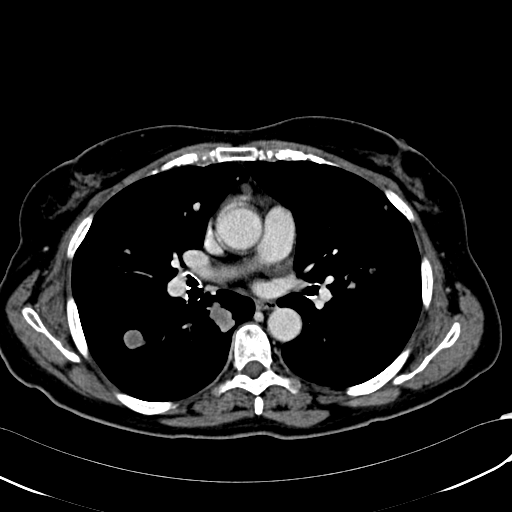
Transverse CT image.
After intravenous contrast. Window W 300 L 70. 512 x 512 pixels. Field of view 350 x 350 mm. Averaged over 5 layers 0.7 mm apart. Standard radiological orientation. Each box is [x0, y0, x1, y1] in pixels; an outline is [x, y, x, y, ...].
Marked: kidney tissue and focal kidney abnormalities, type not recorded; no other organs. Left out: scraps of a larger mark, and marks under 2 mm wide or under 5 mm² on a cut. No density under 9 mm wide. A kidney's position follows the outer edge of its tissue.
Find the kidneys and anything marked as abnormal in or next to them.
No kidney is on this slice, which lies about 15 cm above the level of the kidneys.